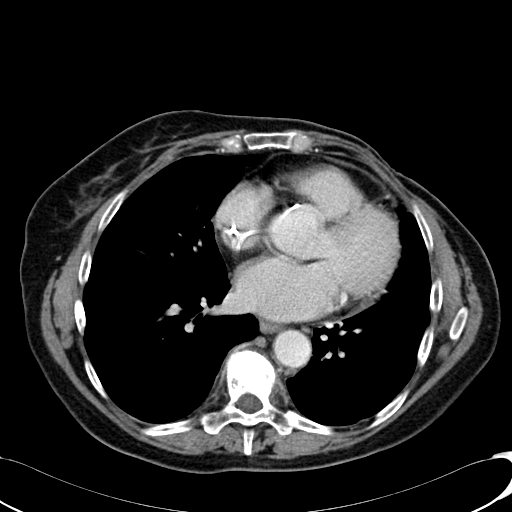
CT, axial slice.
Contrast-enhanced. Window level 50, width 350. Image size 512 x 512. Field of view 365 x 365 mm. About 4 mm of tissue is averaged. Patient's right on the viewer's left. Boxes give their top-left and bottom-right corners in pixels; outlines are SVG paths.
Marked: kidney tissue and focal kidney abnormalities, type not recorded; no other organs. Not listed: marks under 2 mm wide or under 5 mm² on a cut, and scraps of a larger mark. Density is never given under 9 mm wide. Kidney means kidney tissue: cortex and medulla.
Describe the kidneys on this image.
The slice lies above the level of the kidneys, by about 8 cm; no kidney tissue is cut.